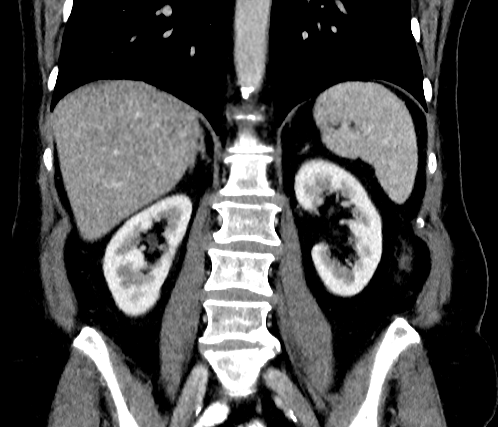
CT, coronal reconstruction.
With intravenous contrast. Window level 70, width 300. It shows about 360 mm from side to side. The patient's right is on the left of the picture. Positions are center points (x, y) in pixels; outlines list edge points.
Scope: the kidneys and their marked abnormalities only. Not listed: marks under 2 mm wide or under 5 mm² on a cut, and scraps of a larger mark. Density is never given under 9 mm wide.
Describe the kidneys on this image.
Right kidney tissue: outline (174, 195) (186, 195) (188, 197) (192, 207) (191, 216) (187, 223) (182, 239) (169, 262) (165, 281) (159, 291) (156, 300) (148, 308) (138, 315) (131, 315) (119, 305) (105, 277) (104, 260) (106, 248) (119, 229) (129, 219) (140, 212) (150, 208) (154, 204). Left kidney tissue: outline (319, 160) (333, 164) (348, 172) (364, 188) (368, 198) (378, 213) (382, 225) (382, 252) (375, 271) (365, 287) (356, 294) (350, 296) (337, 295) (327, 288) (313, 260) (312, 251) (314, 246) (326, 246) (334, 255) (338, 256) (340, 261) (345, 266) (348, 262) (351, 262) (355, 259) (355, 245) (357, 241) (357, 235) (351, 229) (351, 225) (347, 221) (354, 220) (356, 218) (352, 210) (356, 206) (352, 202) (341, 198) (336, 194) (328, 194) (325, 195) (320, 202) (314, 206) (306, 208) (303, 207) (298, 201) (295, 191) (295, 178) (300, 169) (308, 162).
No focal abnormality is marked in either kidney on this image.